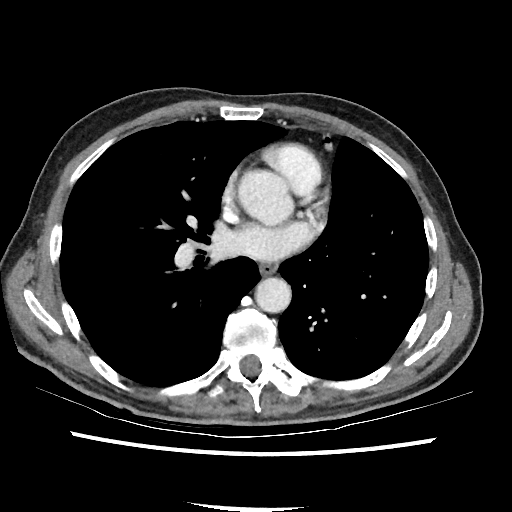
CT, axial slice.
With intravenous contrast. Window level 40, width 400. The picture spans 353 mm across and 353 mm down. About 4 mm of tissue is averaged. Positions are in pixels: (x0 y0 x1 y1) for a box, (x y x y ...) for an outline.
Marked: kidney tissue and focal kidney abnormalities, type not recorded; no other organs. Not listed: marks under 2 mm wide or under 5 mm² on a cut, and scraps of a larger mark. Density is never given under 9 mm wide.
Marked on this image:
The slice lies above the level of the kidneys, by roughly 10 cm; no kidney tissue is cut.